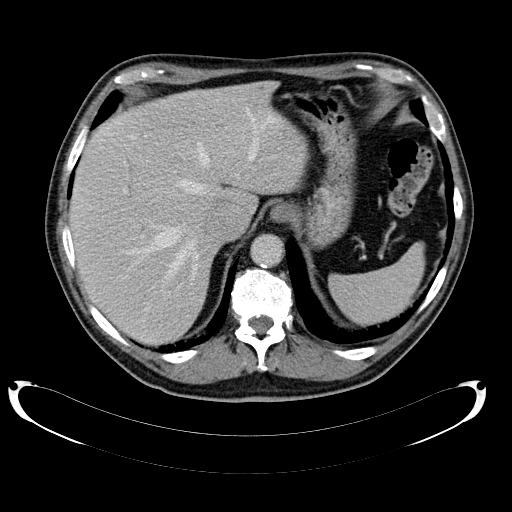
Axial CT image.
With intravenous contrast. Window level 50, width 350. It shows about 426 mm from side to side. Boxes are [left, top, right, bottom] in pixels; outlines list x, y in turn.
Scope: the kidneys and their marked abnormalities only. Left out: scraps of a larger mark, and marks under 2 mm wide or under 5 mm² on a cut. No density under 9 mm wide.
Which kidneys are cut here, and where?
This slice is less than 3 cm above the level of the kidneys and shows no kidney.
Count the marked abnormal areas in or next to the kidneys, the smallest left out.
None.